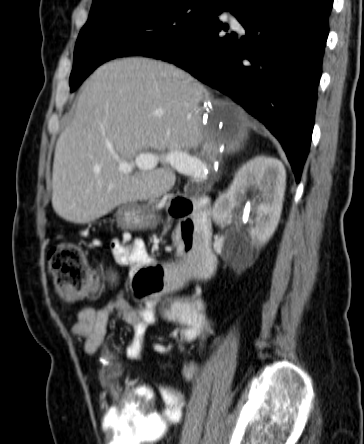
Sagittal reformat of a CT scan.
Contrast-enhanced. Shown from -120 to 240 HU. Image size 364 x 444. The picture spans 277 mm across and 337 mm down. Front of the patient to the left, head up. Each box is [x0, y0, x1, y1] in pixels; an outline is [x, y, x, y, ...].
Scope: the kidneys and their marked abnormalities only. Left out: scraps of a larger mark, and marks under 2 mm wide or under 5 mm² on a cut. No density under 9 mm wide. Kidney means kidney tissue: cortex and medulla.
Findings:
Right kidney tissue: [210, 153, 287, 249].
No abnormality is recorded in the right kidney on this cut.